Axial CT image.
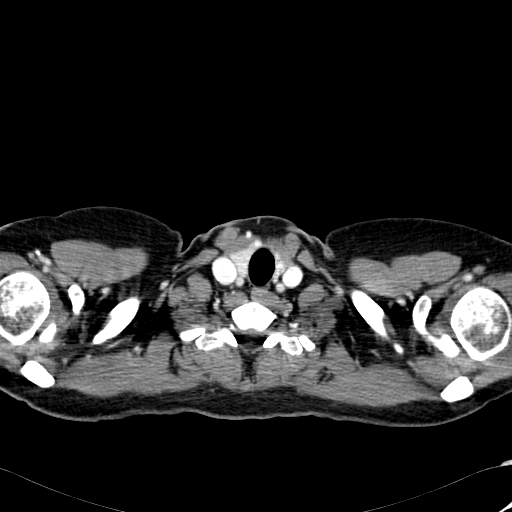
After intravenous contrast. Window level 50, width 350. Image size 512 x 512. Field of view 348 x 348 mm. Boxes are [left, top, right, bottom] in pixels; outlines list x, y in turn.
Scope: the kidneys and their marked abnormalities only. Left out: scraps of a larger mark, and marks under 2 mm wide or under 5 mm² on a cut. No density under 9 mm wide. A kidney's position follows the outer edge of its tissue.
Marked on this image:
This slice is roughly 26 cm above the level of the kidneys and shows no kidney.